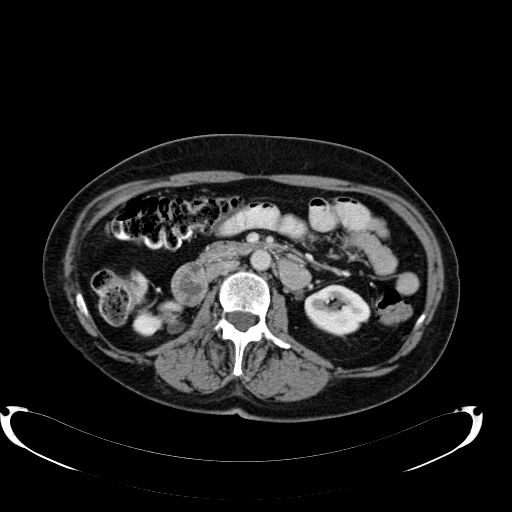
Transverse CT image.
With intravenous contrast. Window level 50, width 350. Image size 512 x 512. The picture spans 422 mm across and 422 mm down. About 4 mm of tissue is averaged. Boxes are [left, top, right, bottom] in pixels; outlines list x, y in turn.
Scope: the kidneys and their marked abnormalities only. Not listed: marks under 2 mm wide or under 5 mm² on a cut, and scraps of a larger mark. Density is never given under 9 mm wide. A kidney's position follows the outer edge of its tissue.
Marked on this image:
Right kidney tissue: outline [166, 302, 175, 302, 179, 304, 182, 304, 183, 306, 181, 312, 176, 312, 164, 315, 161, 318, 161, 319, 163, 320, 163, 325, 161, 326, 161, 329, 156, 331, 154, 334, 149, 336, 143, 336, 140, 334, 135, 328, 135, 320, 138, 316, 138, 314, 140, 314, 144, 311, 148, 311, 155, 315, 158, 315, 163, 313, 161, 312, 160, 308], cut through its lower pole. Left kidney tissue: outline [330, 285, 345, 286, 346, 288, 362, 297, 366, 304, 369, 306, 370, 315, 368, 320, 361, 324, 359, 328, 352, 332, 351, 334, 342, 336, 331, 334, 330, 332, 318, 328, 308, 318, 304, 305, 307, 298, 321, 291, 326, 286].
No lesion is recorded in either kidney on this cut.